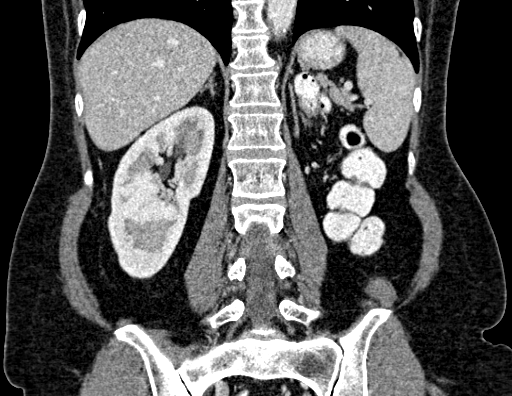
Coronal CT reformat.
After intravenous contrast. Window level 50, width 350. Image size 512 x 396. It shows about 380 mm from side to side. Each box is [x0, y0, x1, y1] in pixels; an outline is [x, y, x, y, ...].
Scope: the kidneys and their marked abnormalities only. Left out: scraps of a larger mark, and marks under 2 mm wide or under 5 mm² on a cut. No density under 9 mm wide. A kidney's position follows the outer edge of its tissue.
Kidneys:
The right renal parenchyma is at [106, 105, 217, 281]. The left renal fossa holds no kidney.
No abnormality is recorded in the right kidney on this cut.